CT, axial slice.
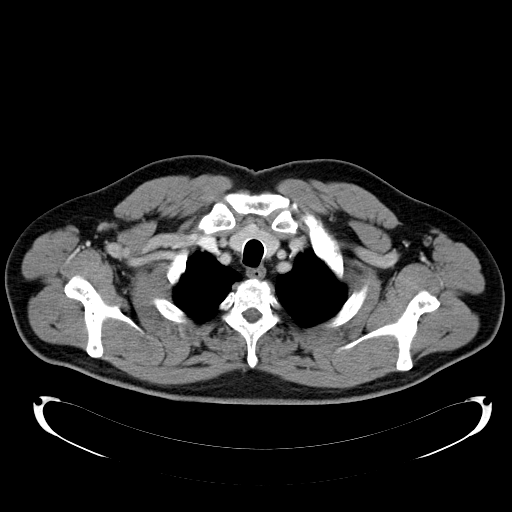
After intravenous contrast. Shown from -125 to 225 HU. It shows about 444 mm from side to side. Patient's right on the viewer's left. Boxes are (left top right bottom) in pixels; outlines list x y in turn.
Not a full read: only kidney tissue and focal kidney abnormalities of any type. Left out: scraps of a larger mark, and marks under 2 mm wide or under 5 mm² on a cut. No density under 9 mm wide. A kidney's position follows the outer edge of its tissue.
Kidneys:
This slice is roughly 27 cm above the level of the kidneys and shows no kidney.